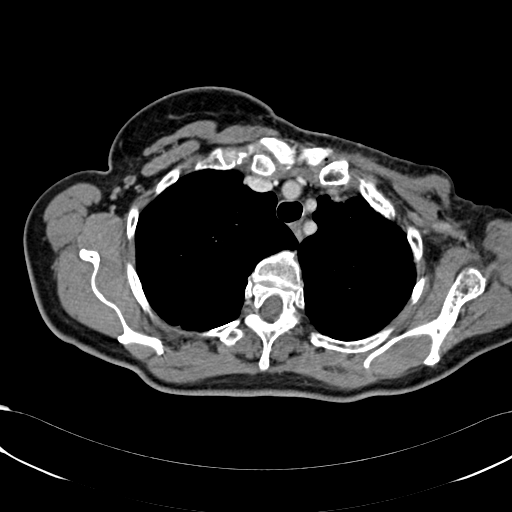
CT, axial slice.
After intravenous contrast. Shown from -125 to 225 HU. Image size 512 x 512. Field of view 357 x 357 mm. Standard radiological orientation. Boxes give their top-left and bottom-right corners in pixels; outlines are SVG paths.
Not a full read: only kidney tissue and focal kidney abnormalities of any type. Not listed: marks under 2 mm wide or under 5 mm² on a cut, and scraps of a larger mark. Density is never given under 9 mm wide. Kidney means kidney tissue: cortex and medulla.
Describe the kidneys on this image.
No kidney is on this slice, which lies about 24 cm above the level of the kidneys.